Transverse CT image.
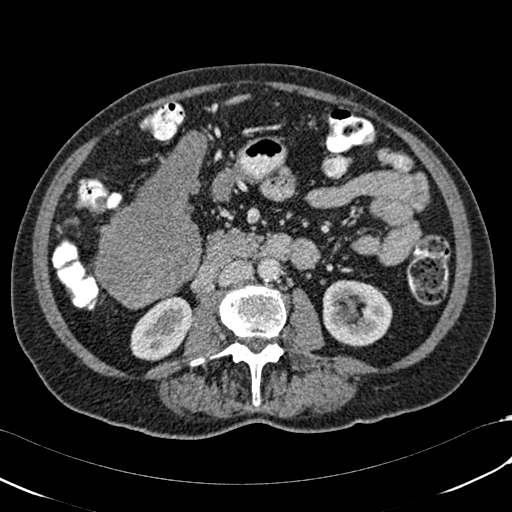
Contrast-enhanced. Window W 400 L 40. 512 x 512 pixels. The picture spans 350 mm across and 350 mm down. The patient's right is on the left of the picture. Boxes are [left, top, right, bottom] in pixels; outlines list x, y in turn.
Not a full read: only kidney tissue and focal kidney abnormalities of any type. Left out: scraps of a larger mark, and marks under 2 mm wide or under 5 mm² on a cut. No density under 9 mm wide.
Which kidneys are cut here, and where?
The right renal parenchyma is at [129, 295, 194, 362], at the level of its lower third. Left kidney tissue: [321, 279, 393, 347].
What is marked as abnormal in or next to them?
No focal abnormality is marked in either kidney on this image.